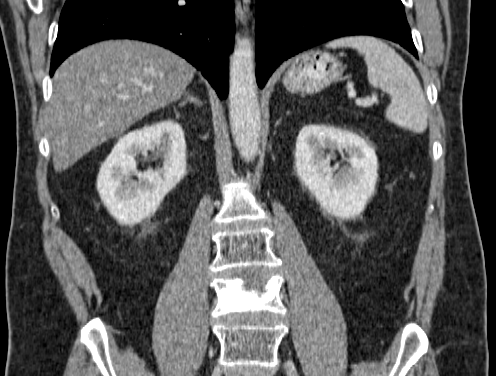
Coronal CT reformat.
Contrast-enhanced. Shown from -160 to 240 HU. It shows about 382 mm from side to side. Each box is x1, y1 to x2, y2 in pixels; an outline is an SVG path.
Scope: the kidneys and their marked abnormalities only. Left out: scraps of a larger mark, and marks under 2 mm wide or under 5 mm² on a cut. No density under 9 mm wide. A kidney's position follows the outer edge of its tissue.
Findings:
Right kidney tissue: x1=94 y1=119 x2=189 y2=226. Left kidney tissue: x1=293 y1=123 x2=379 y2=220.
No focal abnormality is marked in the left kidney on this image.